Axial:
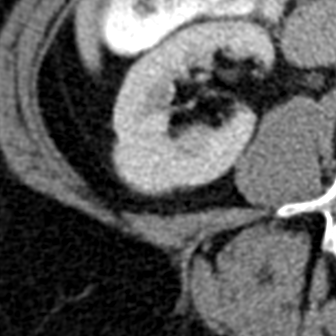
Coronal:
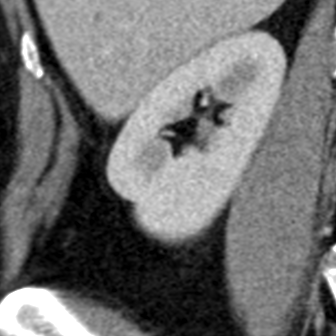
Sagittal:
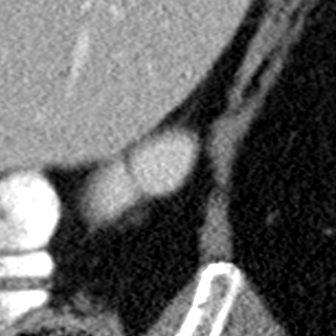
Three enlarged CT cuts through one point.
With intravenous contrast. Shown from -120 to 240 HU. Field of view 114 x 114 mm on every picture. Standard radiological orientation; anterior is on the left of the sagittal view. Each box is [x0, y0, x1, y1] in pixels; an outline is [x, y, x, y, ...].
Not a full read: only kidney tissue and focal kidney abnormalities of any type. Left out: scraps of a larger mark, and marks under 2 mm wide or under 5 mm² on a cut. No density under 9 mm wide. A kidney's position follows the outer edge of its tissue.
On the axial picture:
Right kidney tissue: outline [208, 23, 245, 23, 253, 25, 256, 29, 262, 29, 270, 37, 273, 48, 272, 63, 261, 61, 254, 56, 235, 56, 233, 52, 228, 49, 215, 50, 212, 54, 210, 64, 196, 65, 186, 76, 181, 77, 176, 83, 176, 97, 170, 106, 169, 112, 170, 131, 173, 134, 181, 134, 185, 132, 187, 128, 192, 127, 215, 128, 224, 123, 236, 110, 250, 109, 254, 116, 250, 137, 246, 141, 241, 152, 237, 155, 234, 165, 224, 174, 212, 179, 209, 183, 204, 185, 171, 187, 166, 191, 144, 191, 142, 188, 129, 185, 125, 179, 120, 176, 115, 160, 117, 131, 114, 126, 114, 112, 117, 106, 119, 91, 123, 88, 125, 78, 128, 72, 131, 71, 137, 63, 141, 62, 152, 52, 162, 48, 170, 40, 194, 29, 197, 25].
No focal lesion is recorded in the right kidney on this cut.
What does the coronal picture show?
Right kidney tissue: outline [254, 31, 267, 32, 278, 41, 285, 56, 285, 71, 268, 120, 245, 164, 234, 191, 212, 221, 190, 239, 167, 239, 150, 232, 137, 218, 134, 205, 117, 191, 108, 174, 110, 153, 119, 134, 143, 98, 156, 84, 161, 82, 169, 74, 174, 72, 185, 62, 222, 42, 244, 33].
The right kidney shows no marked focal lesion here.
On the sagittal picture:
Right kidney tissue: outline [167, 130, 185, 131, 193, 136, 196, 143, 197, 150, 194, 163, 183, 183, 175, 190, 160, 196, 145, 197, 139, 200, 114, 219, 94, 219, 89, 210, 89, 192, 93, 178, 102, 167, 115, 156, 124, 157, 129, 150, 143, 139, 155, 136].
No focal lesion is recorded in the right kidney on this cut.